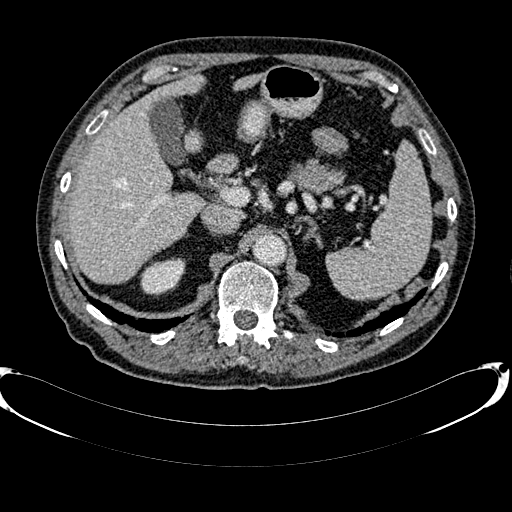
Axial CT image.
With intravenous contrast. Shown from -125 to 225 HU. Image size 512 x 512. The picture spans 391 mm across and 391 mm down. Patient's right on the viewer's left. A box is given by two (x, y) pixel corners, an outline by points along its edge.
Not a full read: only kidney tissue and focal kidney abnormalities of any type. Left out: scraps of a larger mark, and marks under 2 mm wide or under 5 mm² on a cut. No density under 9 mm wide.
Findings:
The right renal parenchyma is at (139, 257)-(187, 296), at the level of its upper pole. The left kidney is not seen on this cut.
No focal abnormality is recorded in the right kidney on this cut.